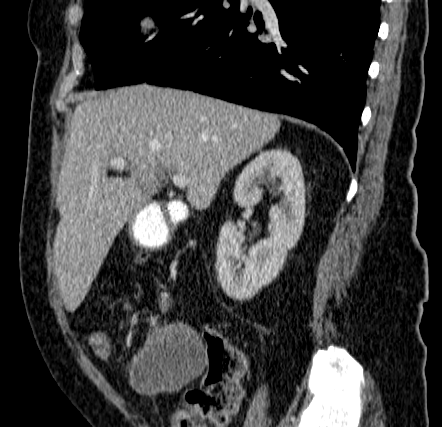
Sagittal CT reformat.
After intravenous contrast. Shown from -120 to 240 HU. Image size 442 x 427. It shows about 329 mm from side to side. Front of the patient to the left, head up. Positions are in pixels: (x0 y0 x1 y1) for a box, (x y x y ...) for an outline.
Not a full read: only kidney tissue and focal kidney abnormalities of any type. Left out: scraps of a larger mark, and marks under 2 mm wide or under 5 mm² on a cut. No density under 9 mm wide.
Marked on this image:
Right kidney (215 145 308 302).